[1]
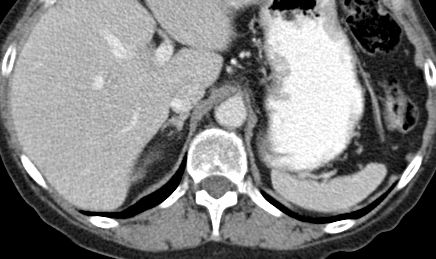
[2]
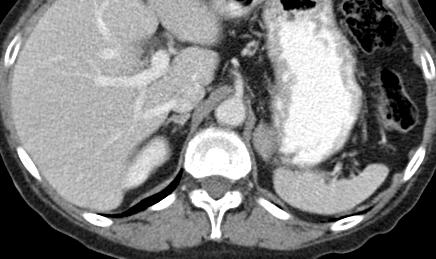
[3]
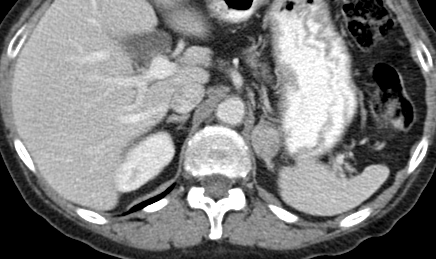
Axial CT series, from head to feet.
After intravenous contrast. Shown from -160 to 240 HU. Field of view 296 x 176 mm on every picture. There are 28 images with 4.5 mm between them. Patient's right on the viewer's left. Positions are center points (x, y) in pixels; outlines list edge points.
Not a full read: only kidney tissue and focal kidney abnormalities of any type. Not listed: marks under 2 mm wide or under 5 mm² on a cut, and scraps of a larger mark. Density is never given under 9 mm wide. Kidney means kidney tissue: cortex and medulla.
The right kidney comes into view on image 1. On image 3, right kidney center (144, 162). No lesion is marked on images 1 to 3.
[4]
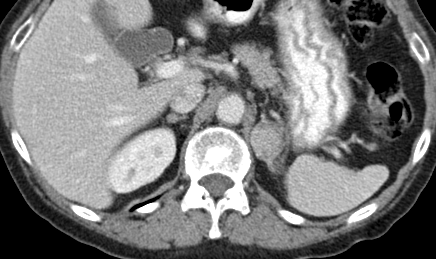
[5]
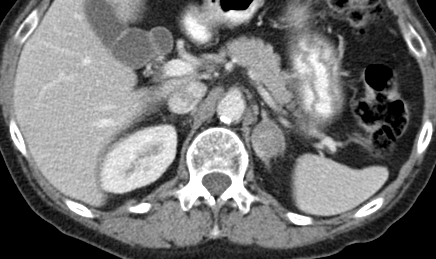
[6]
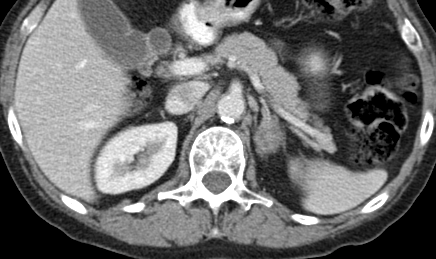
Left kidney: first seen on image 6. On image 4, right kidney center (142, 160). Images 4 to 6: no lesion recorded.
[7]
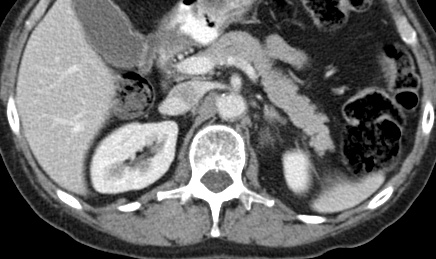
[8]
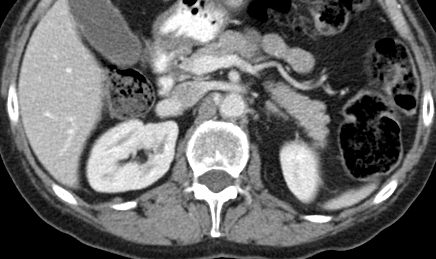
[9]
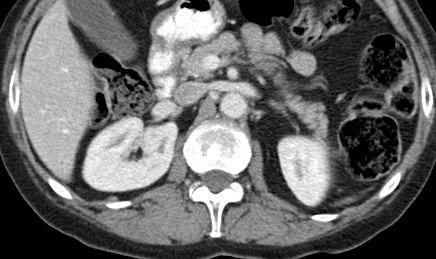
Image 8: right kidney center (132, 156) and left kidney center (299, 172). No lesion is marked on images 7 to 9.
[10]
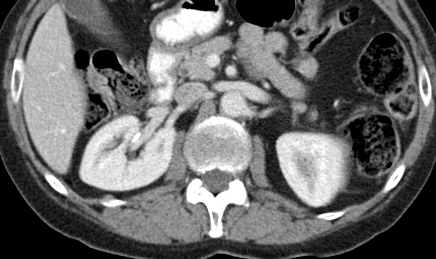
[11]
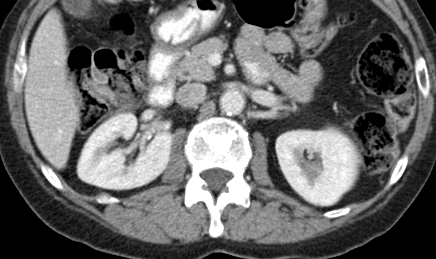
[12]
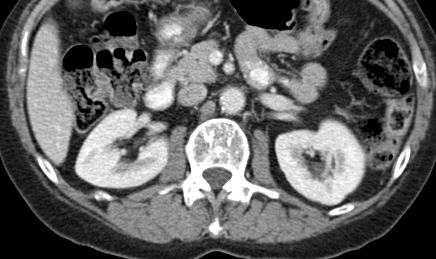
Image 12: right kidney center (121, 148) and left kidney center (319, 163). No lesion is marked on images 10 to 12.
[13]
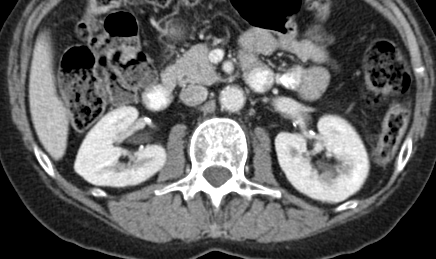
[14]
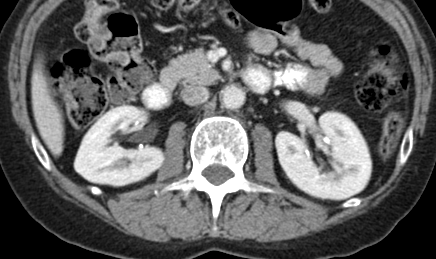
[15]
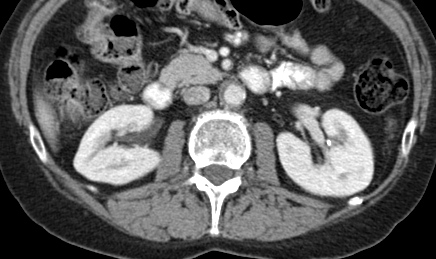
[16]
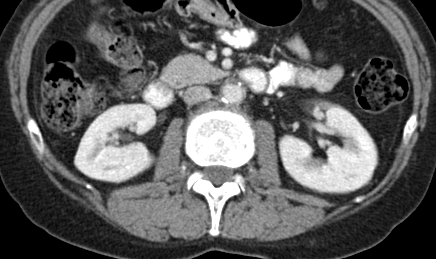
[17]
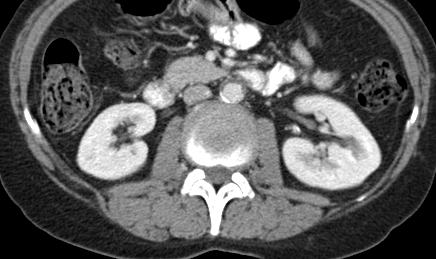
On image 14, right kidney center (118, 146) and left kidney center (323, 155). Images 13 to 17: no lesion recorded.
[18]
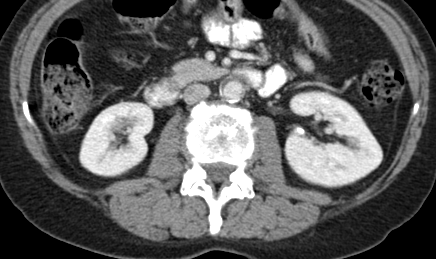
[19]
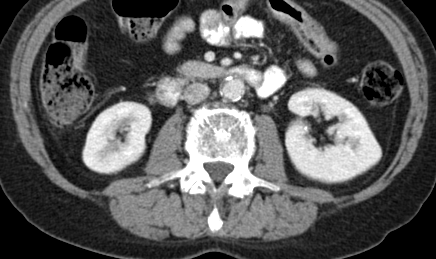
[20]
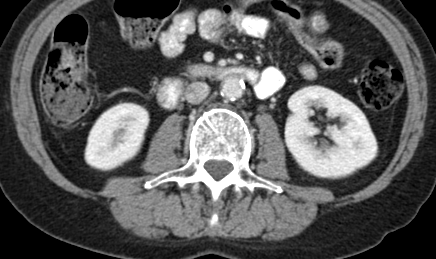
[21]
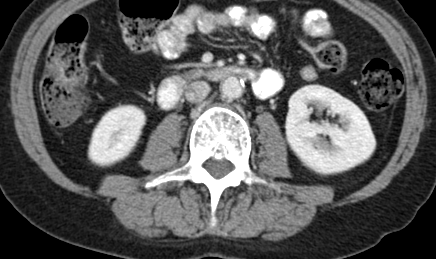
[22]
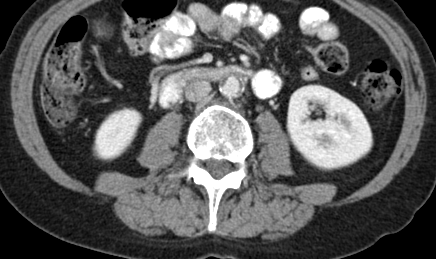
On image 20, right kidney center (117, 136) and left kidney center (331, 131). Images 18 to 22: no lesion recorded.
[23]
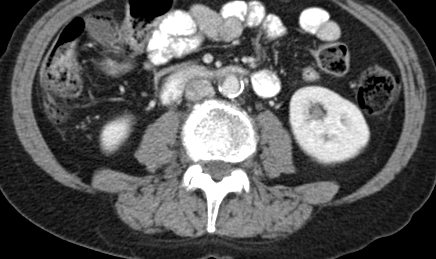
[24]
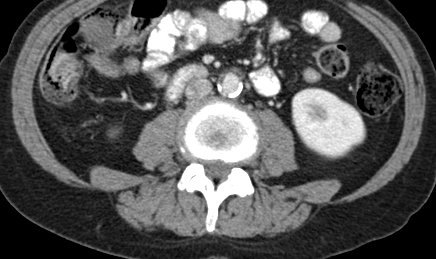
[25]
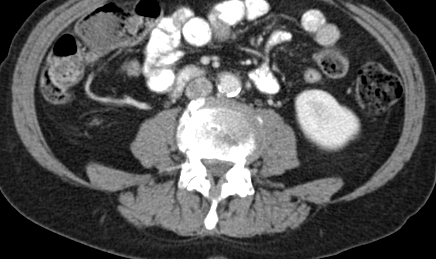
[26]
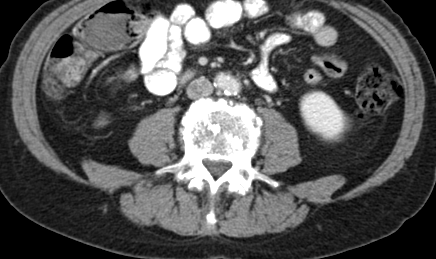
On image 23, right kidney center (116, 135) and left kidney center (329, 125). No lesion is marked on images 23 to 26. The right kidney ends on image 23.
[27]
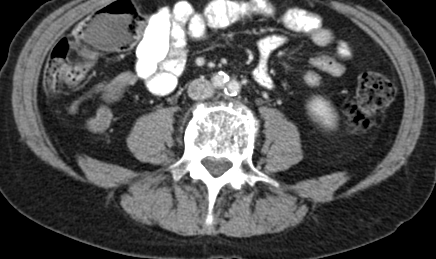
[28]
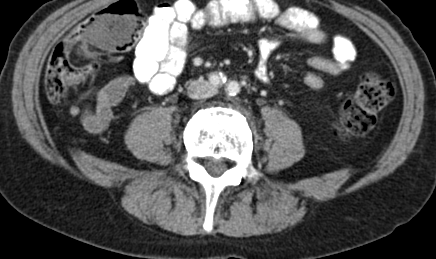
No lesion is marked on images 27 to 28. The left kidney ends on image 27.
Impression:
The right kidney measures about 11 cm from pole to pole (tissue volume about 160 mL), with no marked lesions.
The left kidney measures about 11 cm from pole to pole (tissue volume about 170 mL), with no marked lesions.